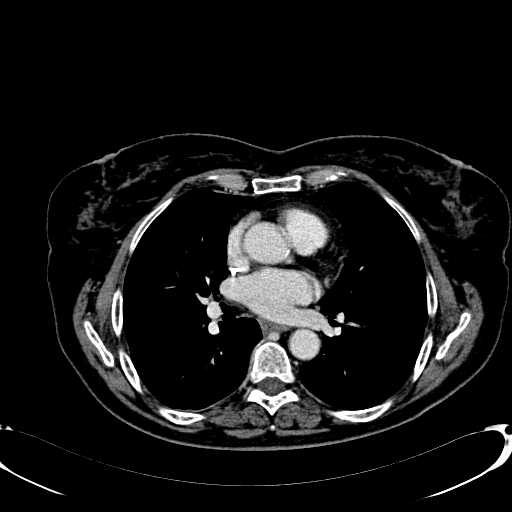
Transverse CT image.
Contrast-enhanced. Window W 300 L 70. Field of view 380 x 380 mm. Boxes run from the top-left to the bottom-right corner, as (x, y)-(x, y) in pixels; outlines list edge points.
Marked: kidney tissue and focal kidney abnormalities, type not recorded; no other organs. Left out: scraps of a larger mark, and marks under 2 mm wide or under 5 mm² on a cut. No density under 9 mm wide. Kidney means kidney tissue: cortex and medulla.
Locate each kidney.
No kidney is on this slice, which lies about 12 cm above the level of the kidneys.
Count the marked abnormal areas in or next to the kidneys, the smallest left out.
None.